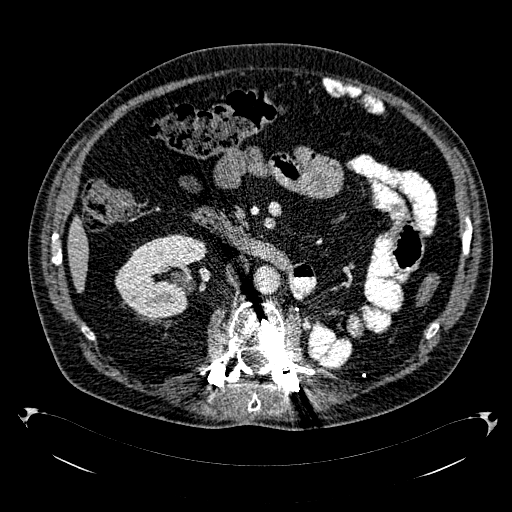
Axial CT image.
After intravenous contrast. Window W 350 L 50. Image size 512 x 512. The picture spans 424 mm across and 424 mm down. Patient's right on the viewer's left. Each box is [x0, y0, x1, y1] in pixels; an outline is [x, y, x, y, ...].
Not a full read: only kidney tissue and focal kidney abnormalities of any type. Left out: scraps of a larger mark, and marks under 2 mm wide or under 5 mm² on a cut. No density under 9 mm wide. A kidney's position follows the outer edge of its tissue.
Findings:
Right kidney tissue: outline [170, 236, 186, 237, 200, 242, 206, 250, 205, 258, 200, 261, 190, 262, 184, 266, 173, 266, 154, 276, 156, 282, 159, 284, 160, 284, 160, 282, 170, 282, 168, 283, 182, 287, 186, 293, 187, 304, 182, 311, 173, 314, 172, 316, 147, 317, 144, 314, 134, 310, 128, 305, 123, 296, 118, 291, 116, 279, 121, 269, 138, 249, 153, 241, 160, 240], at the level of its middle third. There is no left kidney.